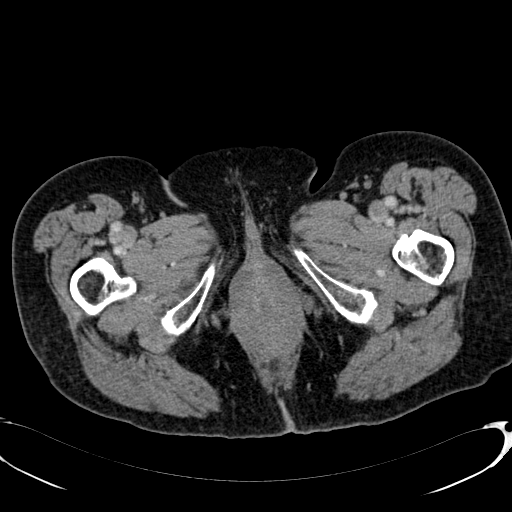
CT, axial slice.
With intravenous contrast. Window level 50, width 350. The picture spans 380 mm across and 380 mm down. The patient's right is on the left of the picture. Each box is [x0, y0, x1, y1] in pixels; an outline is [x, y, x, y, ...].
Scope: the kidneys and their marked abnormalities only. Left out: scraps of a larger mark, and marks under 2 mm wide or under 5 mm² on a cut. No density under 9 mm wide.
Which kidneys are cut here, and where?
The slice lies below the level of the kidneys, by roughly 18 cm; no kidney tissue is cut.
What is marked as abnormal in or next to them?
None.